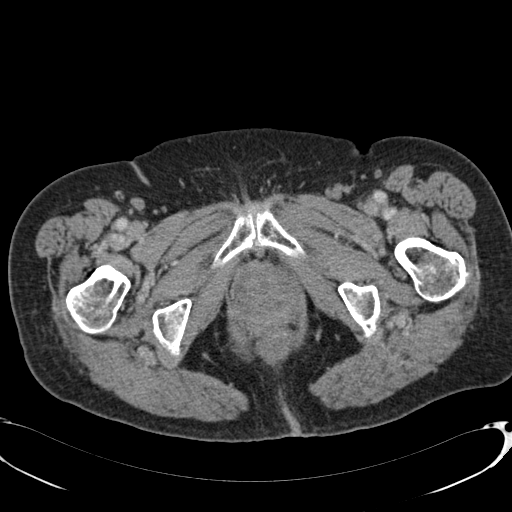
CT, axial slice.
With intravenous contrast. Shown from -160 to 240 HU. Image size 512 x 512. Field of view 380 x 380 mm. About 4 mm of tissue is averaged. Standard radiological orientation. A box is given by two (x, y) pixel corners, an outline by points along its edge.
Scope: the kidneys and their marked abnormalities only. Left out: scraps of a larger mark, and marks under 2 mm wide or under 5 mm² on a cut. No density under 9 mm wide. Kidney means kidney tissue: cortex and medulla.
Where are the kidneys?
No kidney is on this slice, which lies about 16 cm below the level of the kidneys.
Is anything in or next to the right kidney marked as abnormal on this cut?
No.
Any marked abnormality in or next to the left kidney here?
No.